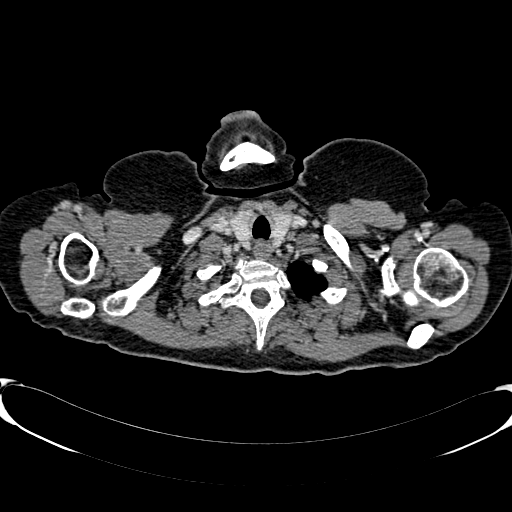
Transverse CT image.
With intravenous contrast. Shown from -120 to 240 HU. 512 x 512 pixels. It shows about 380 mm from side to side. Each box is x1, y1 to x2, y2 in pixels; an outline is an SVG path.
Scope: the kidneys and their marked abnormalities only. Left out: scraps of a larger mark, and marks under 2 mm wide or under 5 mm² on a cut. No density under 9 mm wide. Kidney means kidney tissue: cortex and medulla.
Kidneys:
The slice lies above the level of the kidneys, by roughly 20 cm; no kidney tissue is cut.